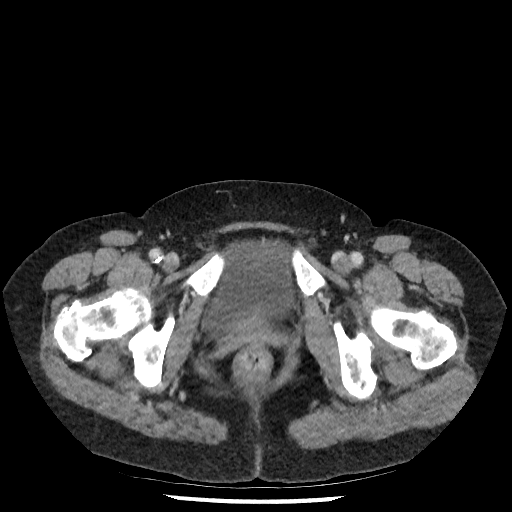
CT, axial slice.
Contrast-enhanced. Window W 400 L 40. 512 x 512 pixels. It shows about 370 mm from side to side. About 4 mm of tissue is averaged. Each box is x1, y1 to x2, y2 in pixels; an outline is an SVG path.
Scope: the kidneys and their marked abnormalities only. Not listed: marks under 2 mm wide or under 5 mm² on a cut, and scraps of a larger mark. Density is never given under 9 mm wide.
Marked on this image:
No kidney is on this slice, which lies about 16 cm below the level of the kidneys.